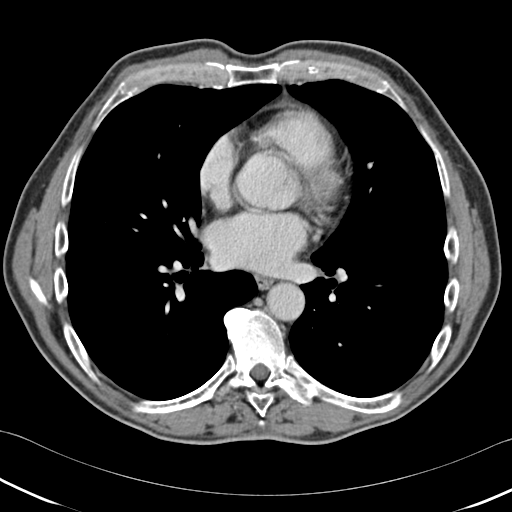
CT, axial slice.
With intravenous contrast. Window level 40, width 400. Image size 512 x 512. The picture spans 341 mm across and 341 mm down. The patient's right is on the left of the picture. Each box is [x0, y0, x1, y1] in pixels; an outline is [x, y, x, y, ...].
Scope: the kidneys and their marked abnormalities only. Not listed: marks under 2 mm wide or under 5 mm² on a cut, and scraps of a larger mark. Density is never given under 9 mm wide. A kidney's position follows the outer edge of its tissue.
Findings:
This slice is about 10 cm above the level of the kidneys and shows no kidney.